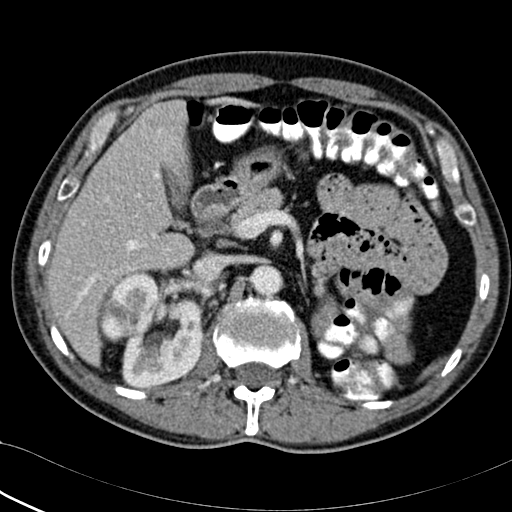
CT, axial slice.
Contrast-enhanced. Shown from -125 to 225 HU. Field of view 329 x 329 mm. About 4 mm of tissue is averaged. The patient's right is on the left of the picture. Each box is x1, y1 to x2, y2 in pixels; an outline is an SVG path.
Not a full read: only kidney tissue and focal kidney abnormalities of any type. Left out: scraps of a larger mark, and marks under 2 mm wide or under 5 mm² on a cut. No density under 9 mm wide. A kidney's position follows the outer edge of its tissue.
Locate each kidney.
Right kidney tissue: outline M143 275L149 277L154 282L157 288V307L155 317L144 333L142 339L144 344L150 346L161 345L167 339L179 331L178 324L180 322V320L177 317L172 318L170 316V311L173 306L186 302H193L199 308L203 322L202 347L195 366L185 373L183 376H179L166 384L154 385L148 388L133 387L132 385H129L127 380L126 382L124 381V352L127 349L129 337L120 336L116 338H109L104 331V314L111 300L112 291L117 283L120 280L128 278L130 276Z. There is no left kidney.
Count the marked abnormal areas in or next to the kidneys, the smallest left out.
None.
No focal abnormality is recorded in the right kidney on this cut.